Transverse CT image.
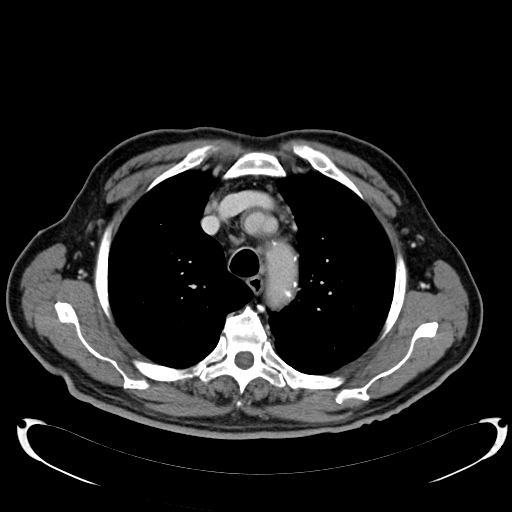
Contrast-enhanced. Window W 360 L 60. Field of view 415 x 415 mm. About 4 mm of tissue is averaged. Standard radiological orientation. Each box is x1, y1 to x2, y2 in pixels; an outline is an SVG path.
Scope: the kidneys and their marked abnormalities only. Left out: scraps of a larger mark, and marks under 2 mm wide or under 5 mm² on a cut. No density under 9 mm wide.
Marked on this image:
This slice is about 24 cm above the level of the kidneys and shows no kidney.